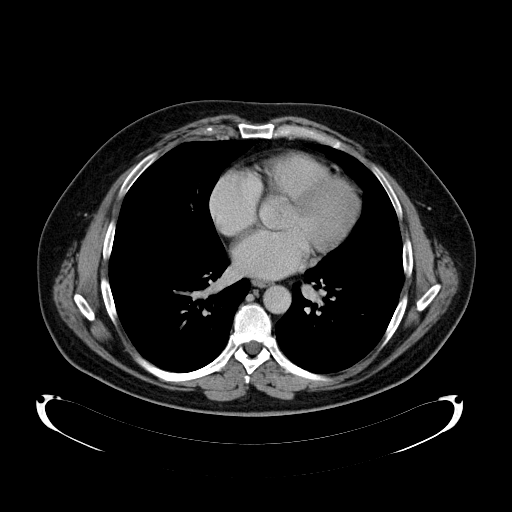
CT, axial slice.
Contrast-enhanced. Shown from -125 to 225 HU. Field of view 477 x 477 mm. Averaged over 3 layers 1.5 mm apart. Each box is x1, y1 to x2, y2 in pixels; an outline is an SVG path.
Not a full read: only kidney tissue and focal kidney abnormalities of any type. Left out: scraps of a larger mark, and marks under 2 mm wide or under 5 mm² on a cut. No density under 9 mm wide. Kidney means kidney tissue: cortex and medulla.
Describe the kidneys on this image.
This slice is roughly 12 cm above the level of the kidneys and shows no kidney.